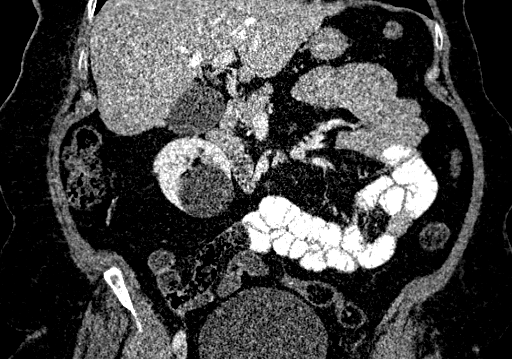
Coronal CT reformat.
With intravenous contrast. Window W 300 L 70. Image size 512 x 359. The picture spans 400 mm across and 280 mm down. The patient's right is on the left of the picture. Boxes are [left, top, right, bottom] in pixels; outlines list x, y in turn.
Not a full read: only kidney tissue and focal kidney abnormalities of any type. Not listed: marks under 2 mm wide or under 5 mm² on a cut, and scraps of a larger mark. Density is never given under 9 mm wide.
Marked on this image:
Right kidney tissue: outline [187, 137, 196, 137, 202, 140, 212, 142, 224, 153, 230, 162, 232, 183, 222, 171, 208, 165, 203, 155, 201, 153, 198, 153, 191, 162, 194, 167, 186, 173, 180, 182, 180, 208, 166, 197, 162, 190, 160, 182, 157, 178, 157, 173, 154, 170, 154, 163, 159, 153, 172, 142]. The left kidney is not seen on this cut.
Focal abnormality of the right kidney, lateral part, 5 mm, at [152, 171, 158, 180]. 43 mm focal abnormality of the right kidney, medial part, outline [196, 164, 207, 164, 222, 170, 233, 186, 233, 199, 224, 210, 209, 218, 197, 218, 193, 216, 185, 211, 181, 207, 179, 202, 180, 181, 186, 172]; mean about 10 HU, lower than the kidney tissue beside it (about 155 HU).
Impression: two marked focal abnormalities on this image, the largest 43 mm on the right.